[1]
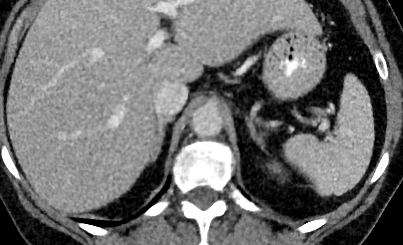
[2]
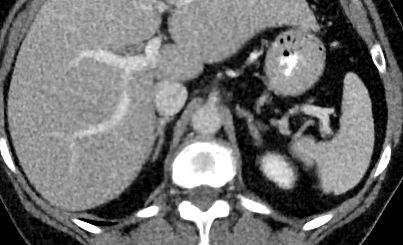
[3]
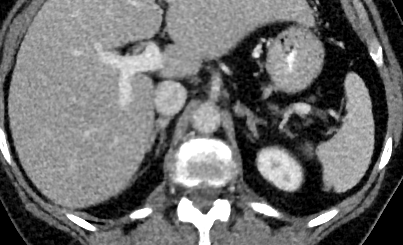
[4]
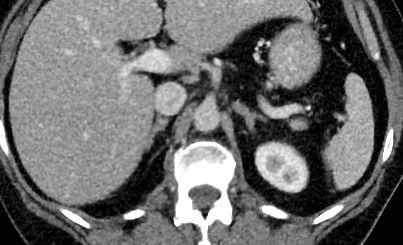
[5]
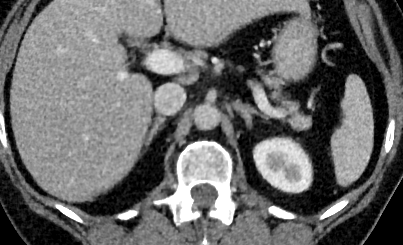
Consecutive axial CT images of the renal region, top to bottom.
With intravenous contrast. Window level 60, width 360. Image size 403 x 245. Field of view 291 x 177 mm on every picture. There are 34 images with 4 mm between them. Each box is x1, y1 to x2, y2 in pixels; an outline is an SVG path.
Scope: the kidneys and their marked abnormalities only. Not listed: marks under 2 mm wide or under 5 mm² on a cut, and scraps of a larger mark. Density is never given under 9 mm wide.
The left kidney comes into view on image 2. No focal abnormality is marked on images 1 to 5.
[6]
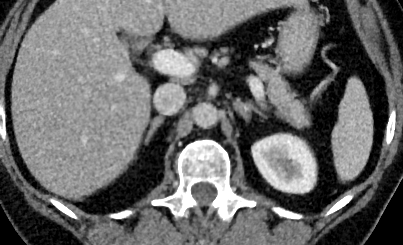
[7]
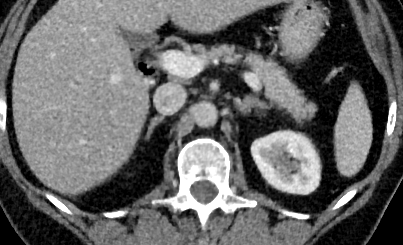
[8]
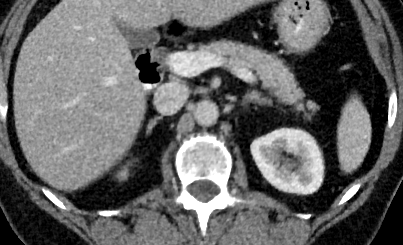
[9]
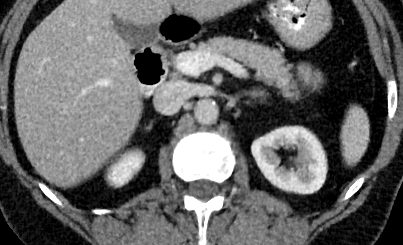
Right kidney: first seen on image 9. On image 8, left kidney x1=249 y1=127 x2=326 y2=197. No focal abnormality is marked on images 6 to 9.
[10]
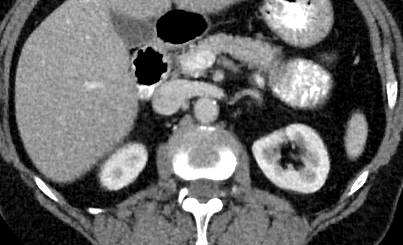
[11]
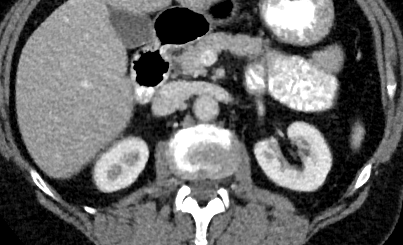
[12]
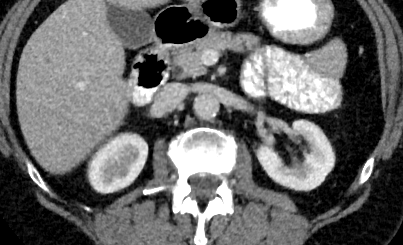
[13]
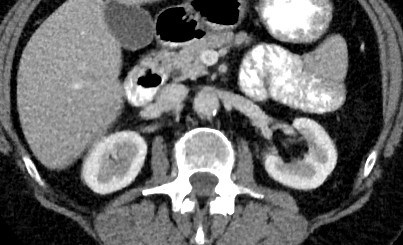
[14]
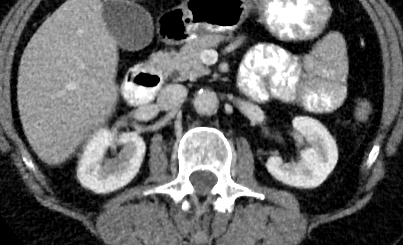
On image 14, right kidney x1=76 y1=128 x2=147 y2=195 and left kidney x1=265 y1=115 x2=340 y2=190. No focal abnormality is marked on images 10 to 14.
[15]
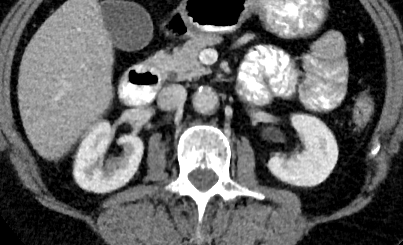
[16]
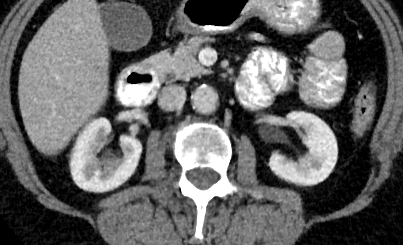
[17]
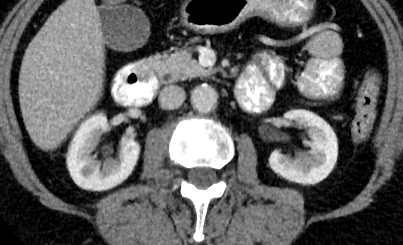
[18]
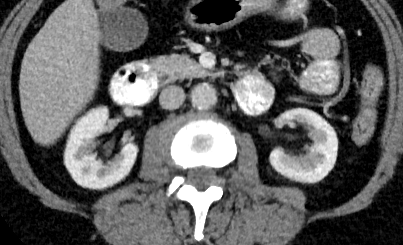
Image 18: right kidney x1=63 y1=106 x2=138 y2=191 and left kidney x1=268 y1=106 x2=340 y2=184. No focal abnormality is marked on images 15 to 18.
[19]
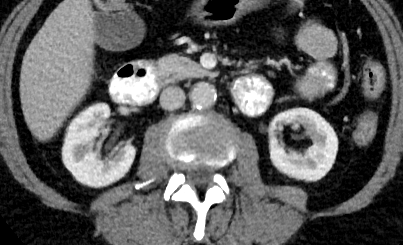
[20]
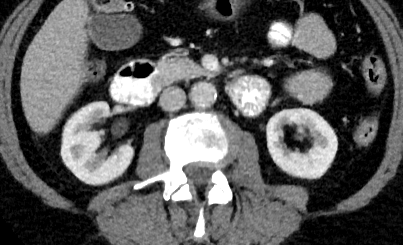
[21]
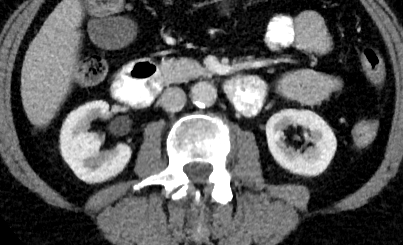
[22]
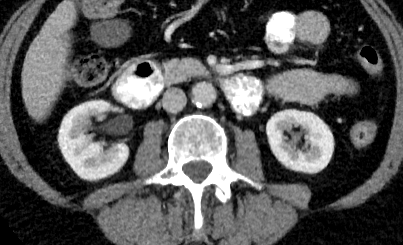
Image 22: right kidney x1=56 y1=98 x2=129 y2=182 and left kidney x1=264 y1=107 x2=335 y2=174. No focal abnormality is marked on images 19 to 22.
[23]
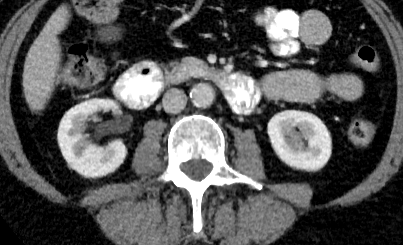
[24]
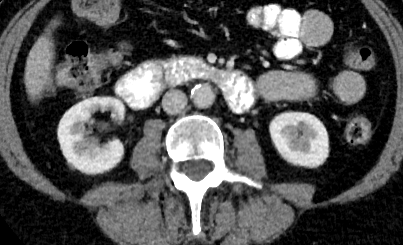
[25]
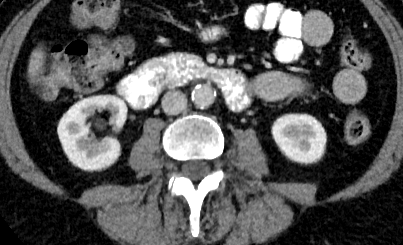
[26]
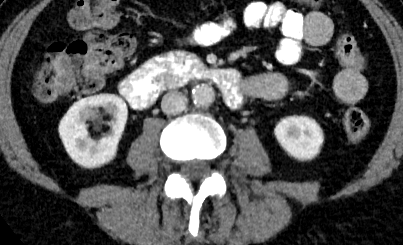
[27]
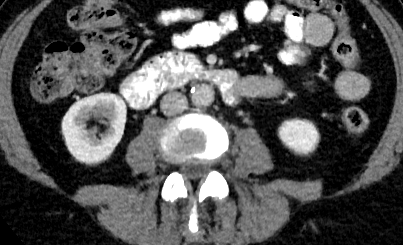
Image 24: right kidney x1=55 y1=95 x2=126 y2=176 and left kidney x1=268 y1=110 x2=331 y2=170. Images 23 to 27: no focal abnormality recorded.
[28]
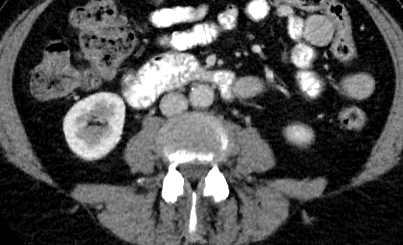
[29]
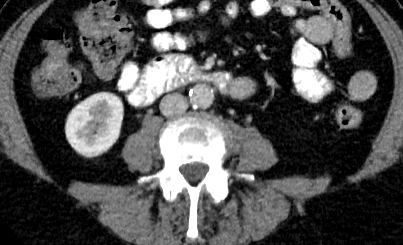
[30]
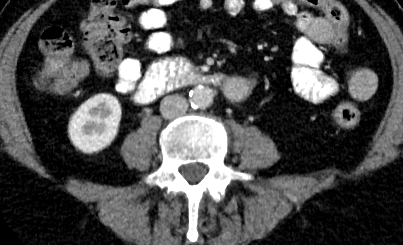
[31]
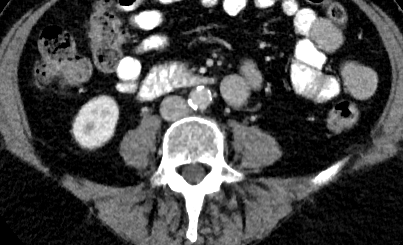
Image 30: right kidney x1=67 y1=92 x2=122 y2=154. No focal abnormality is marked on images 28 to 31. Left kidney: last seen on image 28.
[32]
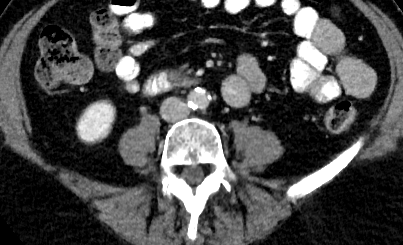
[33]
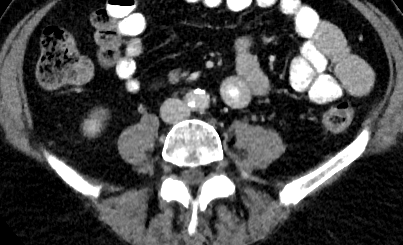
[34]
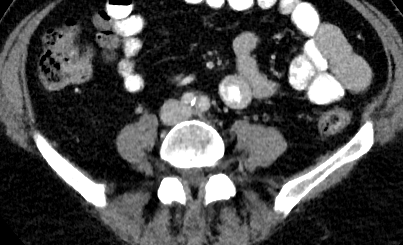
Image 32: right kidney x1=76 y1=100 x2=116 y2=144. Images 32 to 34: no focal abnormality recorded. Right kidney: last seen on image 33.
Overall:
The right kidney measures about 11.5 cm from pole to pole (tissue volume about 130 mL), with no marked focal abnormalities.
The left kidney measures about 11.5 cm from pole to pole (tissue volume about 140 mL), with no marked focal abnormalities.